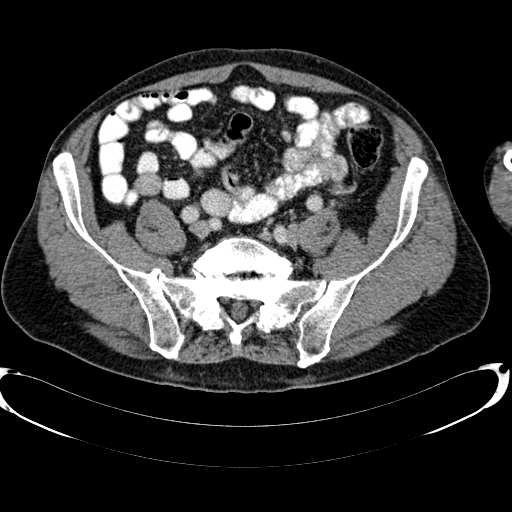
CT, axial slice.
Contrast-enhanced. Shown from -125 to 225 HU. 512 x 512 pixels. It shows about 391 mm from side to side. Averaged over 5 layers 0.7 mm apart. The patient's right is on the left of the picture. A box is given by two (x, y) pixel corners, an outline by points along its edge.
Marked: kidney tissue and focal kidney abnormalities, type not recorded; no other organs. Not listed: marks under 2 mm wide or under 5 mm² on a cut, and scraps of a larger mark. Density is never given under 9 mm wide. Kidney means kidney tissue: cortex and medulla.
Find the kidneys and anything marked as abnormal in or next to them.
This slice is about 6 cm below the level of the kidneys and shows no kidney.